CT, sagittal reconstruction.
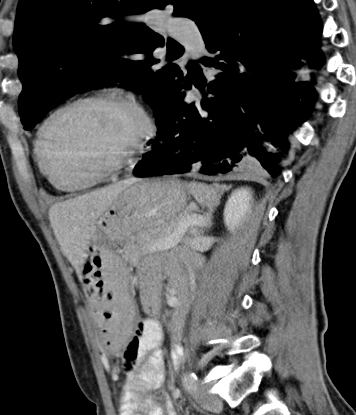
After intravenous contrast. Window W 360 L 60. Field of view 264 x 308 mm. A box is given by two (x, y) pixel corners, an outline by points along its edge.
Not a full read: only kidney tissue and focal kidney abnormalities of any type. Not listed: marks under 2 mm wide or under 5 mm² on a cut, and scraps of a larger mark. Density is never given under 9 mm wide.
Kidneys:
Left kidney (222, 186)-(255, 231).
No focal abnormality is recorded in the left kidney on this cut.